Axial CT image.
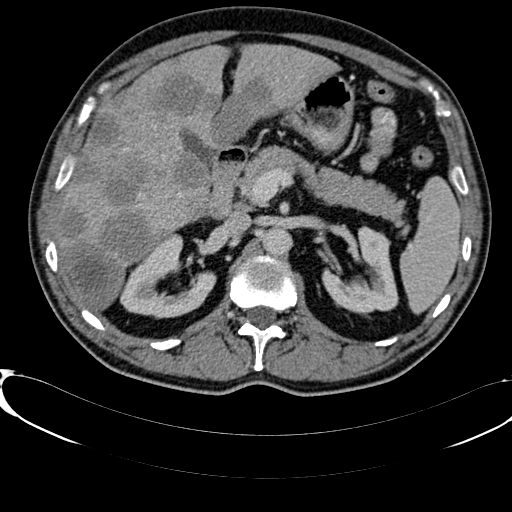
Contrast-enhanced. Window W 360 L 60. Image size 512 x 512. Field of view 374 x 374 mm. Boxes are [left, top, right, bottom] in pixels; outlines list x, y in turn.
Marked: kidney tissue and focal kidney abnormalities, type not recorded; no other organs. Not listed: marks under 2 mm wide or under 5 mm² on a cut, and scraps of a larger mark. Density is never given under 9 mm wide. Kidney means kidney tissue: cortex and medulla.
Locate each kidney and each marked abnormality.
The right renal parenchyma is at [120, 233, 217, 319]. Left kidney tissue: [321, 225, 400, 315].
No focal abnormality is marked in the left kidney on this image.